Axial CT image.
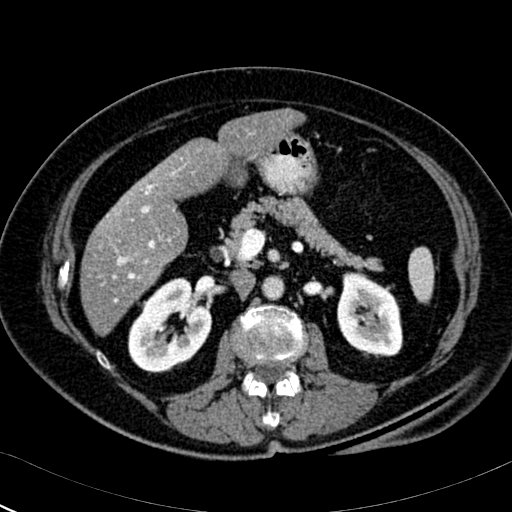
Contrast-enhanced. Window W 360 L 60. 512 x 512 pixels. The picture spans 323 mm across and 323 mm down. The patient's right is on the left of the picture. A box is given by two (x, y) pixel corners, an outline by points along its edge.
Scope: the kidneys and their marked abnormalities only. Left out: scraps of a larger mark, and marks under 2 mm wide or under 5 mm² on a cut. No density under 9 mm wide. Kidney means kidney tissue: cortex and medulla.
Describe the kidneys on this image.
Right kidney tissue: outline (175, 280) (185, 280) (188, 282) (191, 286) (191, 297) (180, 312) (172, 314) (163, 322) (157, 331) (157, 337) (163, 342) (170, 344) (175, 340) (177, 335) (183, 335) (185, 333) (184, 327) (188, 325) (185, 318) (186, 314) (191, 308) (194, 307) (202, 307) (208, 311) (212, 319) (212, 327) (210, 328) (209, 333) (206, 336) (204, 342) (189, 358) (181, 362) (175, 363) (167, 370) (161, 372) (147, 371) (135, 361) (131, 354) (129, 348) (132, 329) (134, 324) (142, 316) (147, 303) (153, 296) (168, 283). Left kidney tissue: outline (347, 276) (359, 276) (365, 278) (380, 288) (386, 290) (394, 298) (398, 307) (399, 327) (400, 327) (400, 323) (402, 332) (401, 347) (399, 348) (396, 354) (383, 355) (363, 351) (362, 349) (353, 346) (346, 338) (340, 325) (338, 317) (338, 307) (340, 306) (345, 291) (344, 278); the slice crosses its upper third.
No focal abnormality is marked in either kidney on this image.